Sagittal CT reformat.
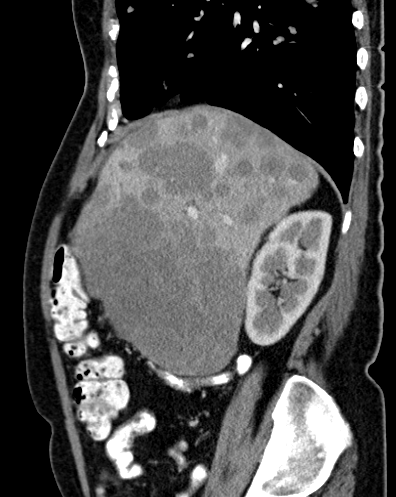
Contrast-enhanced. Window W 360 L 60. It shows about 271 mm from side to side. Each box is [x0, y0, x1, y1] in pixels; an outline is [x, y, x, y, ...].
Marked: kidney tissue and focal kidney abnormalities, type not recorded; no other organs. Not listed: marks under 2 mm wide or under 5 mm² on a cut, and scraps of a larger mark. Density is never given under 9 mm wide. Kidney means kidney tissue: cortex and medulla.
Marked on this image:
The right renal parenchyma is at [243, 209, 334, 348].
No focal lesion is recorded in the right kidney on this cut.